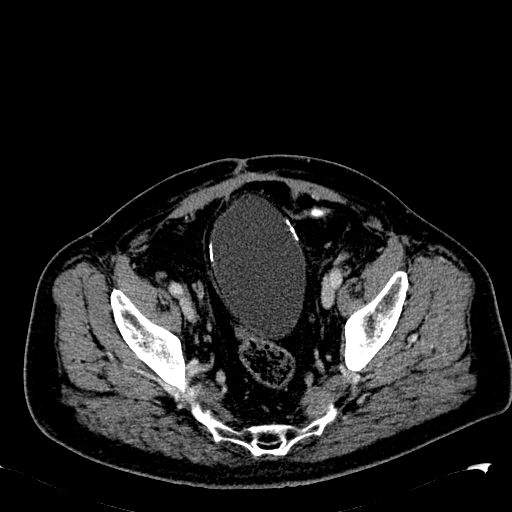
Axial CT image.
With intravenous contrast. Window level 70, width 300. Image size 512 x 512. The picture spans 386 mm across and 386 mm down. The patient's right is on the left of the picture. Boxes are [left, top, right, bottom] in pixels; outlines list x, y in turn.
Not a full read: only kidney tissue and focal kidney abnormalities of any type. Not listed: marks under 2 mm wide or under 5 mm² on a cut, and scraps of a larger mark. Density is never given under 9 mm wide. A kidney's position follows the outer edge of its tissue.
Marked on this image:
This slice is roughly 9 cm below the level of the kidney and shows no kidney.